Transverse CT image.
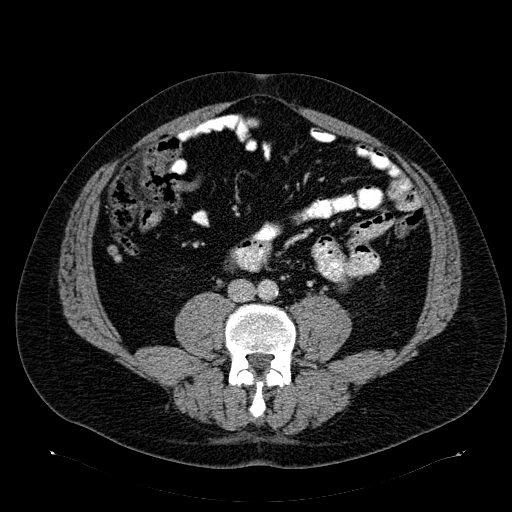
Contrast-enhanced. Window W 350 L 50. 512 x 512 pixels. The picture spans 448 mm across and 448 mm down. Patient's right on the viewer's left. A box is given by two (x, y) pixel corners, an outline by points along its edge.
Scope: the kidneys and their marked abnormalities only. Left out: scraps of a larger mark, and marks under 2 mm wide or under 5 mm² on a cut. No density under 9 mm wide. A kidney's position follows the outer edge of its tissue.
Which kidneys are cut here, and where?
The slice lies below the level of the kidneys, by less than 3 cm; no kidney tissue is cut.
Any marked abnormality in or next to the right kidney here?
No.
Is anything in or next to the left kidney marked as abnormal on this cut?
No.